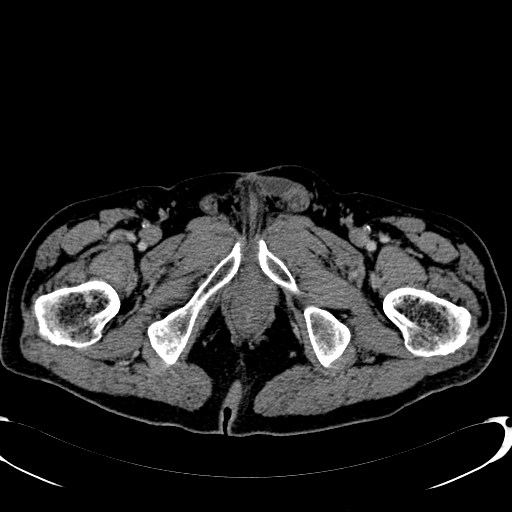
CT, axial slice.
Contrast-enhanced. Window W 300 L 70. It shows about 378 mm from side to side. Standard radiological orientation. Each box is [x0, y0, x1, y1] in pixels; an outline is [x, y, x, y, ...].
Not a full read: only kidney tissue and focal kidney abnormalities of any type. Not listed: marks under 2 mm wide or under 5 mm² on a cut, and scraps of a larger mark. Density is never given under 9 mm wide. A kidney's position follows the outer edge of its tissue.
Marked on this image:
This slice is about 18 cm below the level of the kidneys and shows no kidney.